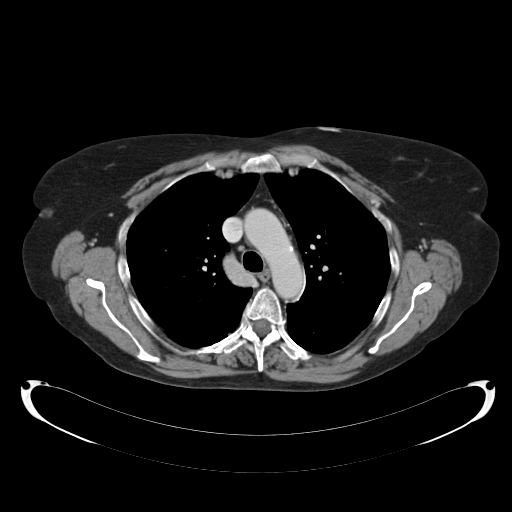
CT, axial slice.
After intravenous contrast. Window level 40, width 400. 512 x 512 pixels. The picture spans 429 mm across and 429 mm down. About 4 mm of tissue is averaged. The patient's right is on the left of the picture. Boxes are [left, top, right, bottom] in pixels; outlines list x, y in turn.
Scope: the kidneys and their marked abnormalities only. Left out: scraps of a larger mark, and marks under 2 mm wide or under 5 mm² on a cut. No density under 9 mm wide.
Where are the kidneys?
This slice is roughly 17 cm above the level of the kidney and shows no kidney.
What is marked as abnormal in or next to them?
None.